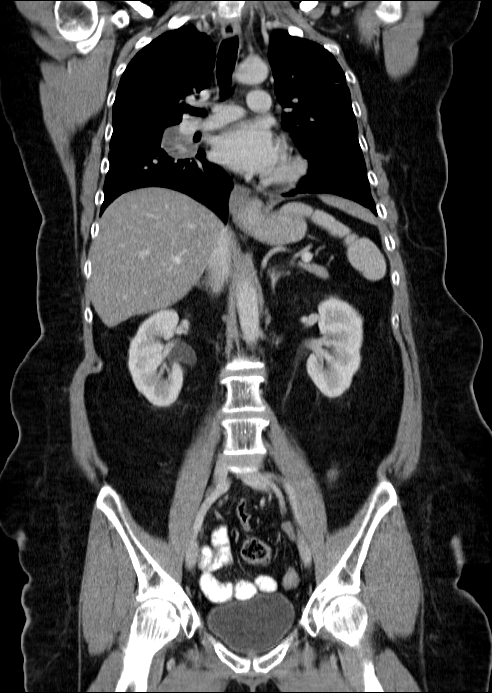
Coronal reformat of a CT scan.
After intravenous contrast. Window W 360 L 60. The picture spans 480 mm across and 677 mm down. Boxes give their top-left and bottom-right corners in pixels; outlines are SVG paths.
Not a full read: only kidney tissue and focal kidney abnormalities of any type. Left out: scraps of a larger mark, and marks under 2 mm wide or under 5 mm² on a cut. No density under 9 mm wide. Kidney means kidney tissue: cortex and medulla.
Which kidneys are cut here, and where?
Right kidney tissue: outline M165 311L176 312L178 315V324L172 330L171 336L165 339L162 337L158 338L160 340L161 352L163 355L162 364L158 369V371L162 378H166L168 376V371L178 362L183 371V377L182 384L176 399L170 405L162 407L153 404L143 393L139 391L129 369L128 360L130 345L137 336L141 325L156 313Z. Left kidney tissue: outline M329 299L340 300L348 304L354 309L363 323V341L362 344H360L359 366L353 375L347 389L338 396L333 398L326 396L319 390L307 370V361L314 351L318 348L319 342L321 347L323 349H326L331 354L332 353V349L325 345V342L328 340L323 336L318 324V309L320 303Z.
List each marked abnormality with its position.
No focal abnormality is marked in either kidney on this image.